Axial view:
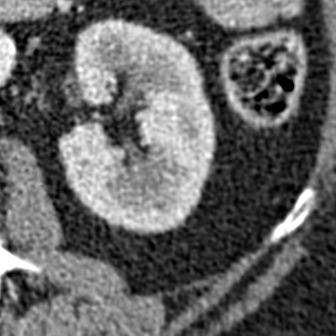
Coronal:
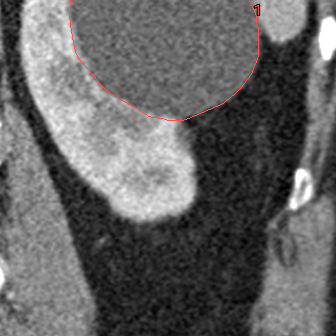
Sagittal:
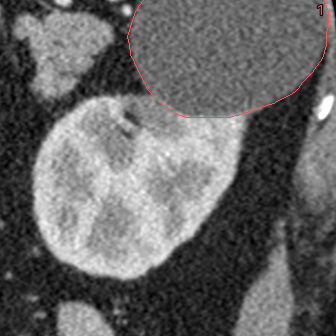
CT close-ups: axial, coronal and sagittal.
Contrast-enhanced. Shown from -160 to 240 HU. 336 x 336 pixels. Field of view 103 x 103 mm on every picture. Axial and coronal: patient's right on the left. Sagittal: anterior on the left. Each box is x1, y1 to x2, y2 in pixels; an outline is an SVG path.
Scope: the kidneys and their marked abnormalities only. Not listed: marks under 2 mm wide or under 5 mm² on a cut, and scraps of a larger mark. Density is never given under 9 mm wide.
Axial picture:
Left kidney x1=56 y1=14 x2=219 y2=233.
Focal lesion of the left kidney, at x1=151 y1=199 x2=168 y2=213; under 5 mm on this cut.
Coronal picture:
Left kidney tissue: outline M28 0H73L72 19L79 55L102 83L115 94L151 115L179 119L180 128L190 142L193 159L196 164V194L191 204L181 214L177 216H164L148 222L124 216L67 161L54 142L44 118L33 100L20 55V36Z (cut off by the picture's edge).
1. Focal lesion of the left kidney, cut off by the picture's edge.
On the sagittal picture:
Left kidney tissue: outline M123 93L131 95H154L170 108L186 116H230L249 110L251 112L240 157L236 163L234 177L216 206L203 219L198 231L191 239L183 242L175 249L164 262L156 265L139 278L127 280L92 276L57 260L40 230L37 213L34 208V167L44 143L54 127L62 118L91 96L112 94L117 97Z.
1. Left renal focal lesion, cut off by the picture's edge.